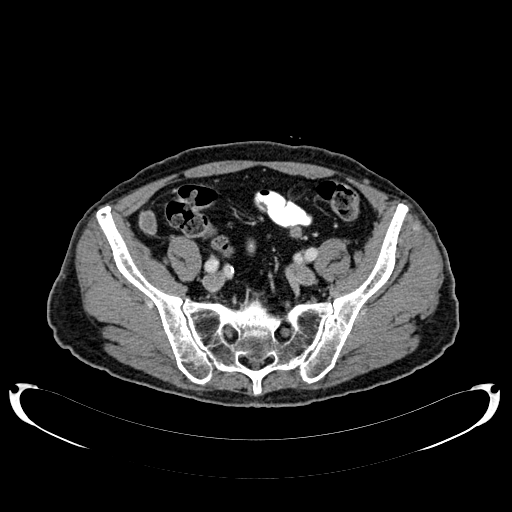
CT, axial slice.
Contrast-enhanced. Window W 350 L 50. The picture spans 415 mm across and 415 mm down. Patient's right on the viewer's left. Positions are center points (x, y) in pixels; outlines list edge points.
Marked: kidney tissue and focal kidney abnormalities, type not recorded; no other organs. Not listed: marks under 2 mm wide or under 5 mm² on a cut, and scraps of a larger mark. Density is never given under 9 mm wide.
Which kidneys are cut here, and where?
This slice is roughly 10 cm below the level of the kidneys and shows no kidney.
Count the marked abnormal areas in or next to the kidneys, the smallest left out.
None.